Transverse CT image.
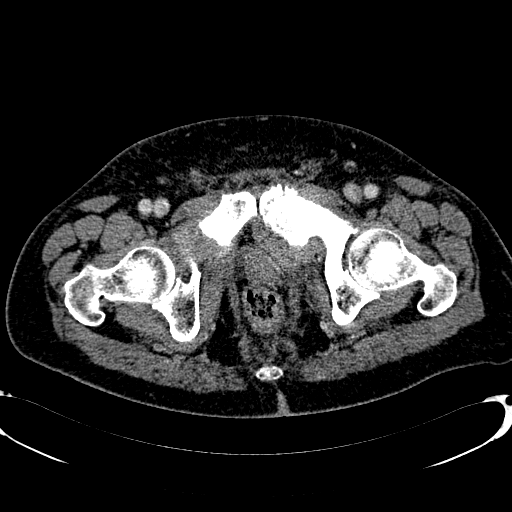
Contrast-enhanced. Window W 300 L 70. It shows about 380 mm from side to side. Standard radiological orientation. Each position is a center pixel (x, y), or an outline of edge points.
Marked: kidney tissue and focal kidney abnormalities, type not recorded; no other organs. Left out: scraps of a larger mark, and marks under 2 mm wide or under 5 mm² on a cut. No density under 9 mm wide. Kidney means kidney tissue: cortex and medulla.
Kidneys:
This slice is about 19 cm below the level of the kidneys and shows no kidney.